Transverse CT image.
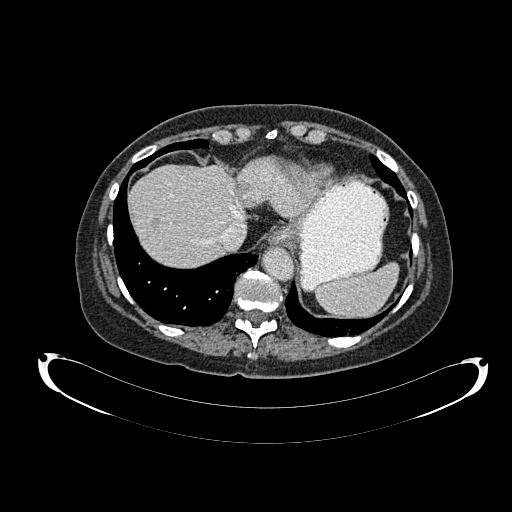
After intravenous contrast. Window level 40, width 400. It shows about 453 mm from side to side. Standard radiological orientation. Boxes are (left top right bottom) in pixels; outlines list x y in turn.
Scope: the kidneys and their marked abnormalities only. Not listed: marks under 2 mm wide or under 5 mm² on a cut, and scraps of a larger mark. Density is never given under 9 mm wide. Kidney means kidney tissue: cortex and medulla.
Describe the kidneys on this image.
This slice is about 5 cm above the level of the kidneys and shows no kidney.